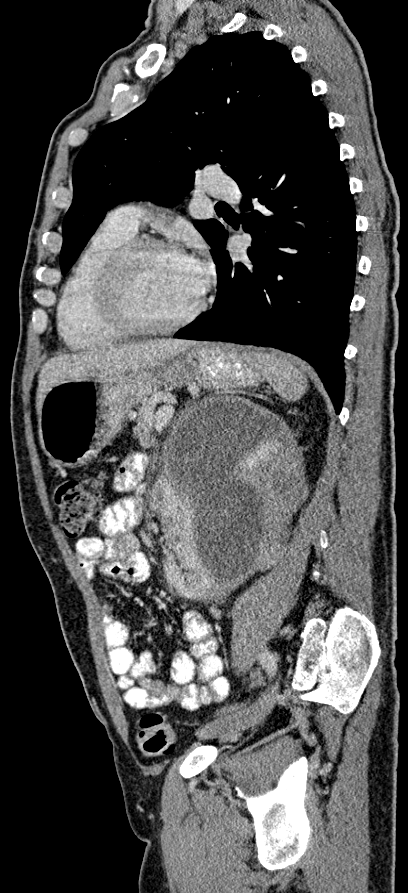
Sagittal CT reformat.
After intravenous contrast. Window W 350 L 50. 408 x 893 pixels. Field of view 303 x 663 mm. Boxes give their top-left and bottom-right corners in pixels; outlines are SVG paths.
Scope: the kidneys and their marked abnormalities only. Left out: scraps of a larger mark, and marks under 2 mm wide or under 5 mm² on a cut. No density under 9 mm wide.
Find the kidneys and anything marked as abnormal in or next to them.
Left kidney tissue: in two parts, outline M155 458L160 459L170 473L168 485L169 490L177 497L183 499L184 510L193 528V552L197 564L199 566L207 568L209 570L208 574L213 577L211 580L213 587L208 591L210 595L207 599H202L194 595L176 594L172 590L165 568L164 558V536L166 526L150 505L153 491L151 485V473Z and outline M286 432L297 443L305 460L309 476V490L301 504L292 514L285 525L284 549L268 568L258 571L257 564L262 559L261 548L259 543L261 534V520L266 509L263 499L250 489L248 483L241 476V473L247 466L249 457L253 452L268 442L285 439Z.
Lesion of the left kidney, 155 mm, outline M226 395L243 399L269 413L286 430V439L270 442L260 447L250 457L246 469L241 474L248 482L250 487L264 499V504L266 508V512L261 522V536L259 541L261 546L262 561L257 565L258 572L242 576V578L248 579L231 591L223 601L219 603H206L203 599L208 597V590L213 585L210 581L211 578L207 575L209 571L197 565L196 559L193 554V529L184 511L183 500L176 497L169 491L168 486L170 475L157 457L165 440L173 431L175 424L185 412L198 403L207 399Z; average density 25 HU, hypodense to the adjacent parenchyma (80 HU).